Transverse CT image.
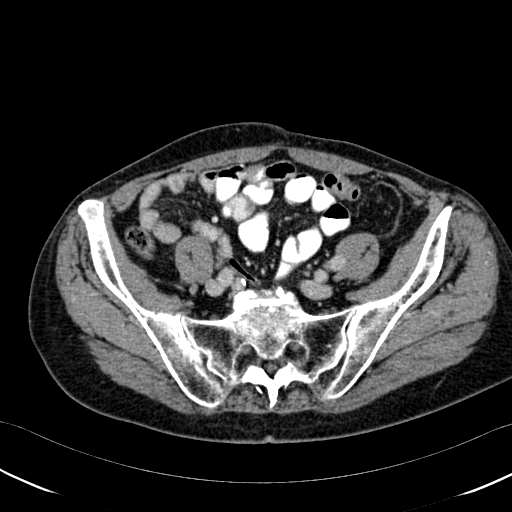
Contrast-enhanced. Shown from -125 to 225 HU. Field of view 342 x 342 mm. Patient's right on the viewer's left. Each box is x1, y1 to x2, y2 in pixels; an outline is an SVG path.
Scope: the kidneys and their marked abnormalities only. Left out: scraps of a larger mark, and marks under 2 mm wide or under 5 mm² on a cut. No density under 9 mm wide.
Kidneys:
No kidney is on this slice, which lies about 6 cm below the level of the kidneys.